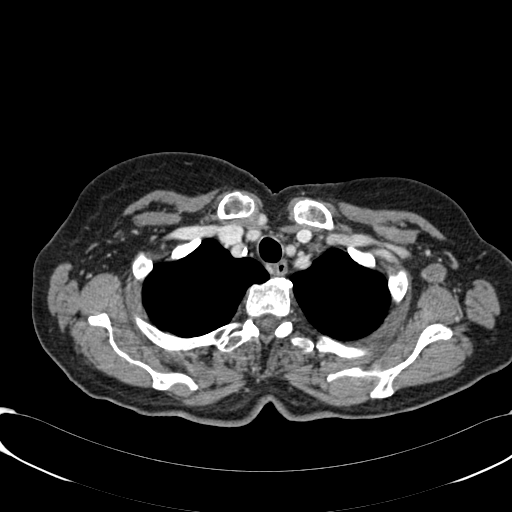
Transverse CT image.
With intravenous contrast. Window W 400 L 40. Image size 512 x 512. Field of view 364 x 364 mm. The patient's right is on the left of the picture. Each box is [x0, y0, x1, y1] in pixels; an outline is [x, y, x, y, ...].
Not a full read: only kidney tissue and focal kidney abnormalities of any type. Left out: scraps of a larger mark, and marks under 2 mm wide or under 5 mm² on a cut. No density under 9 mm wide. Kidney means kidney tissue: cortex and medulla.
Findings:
The slice lies above the level of the kidneys, by roughly 26 cm; no kidney tissue is cut.